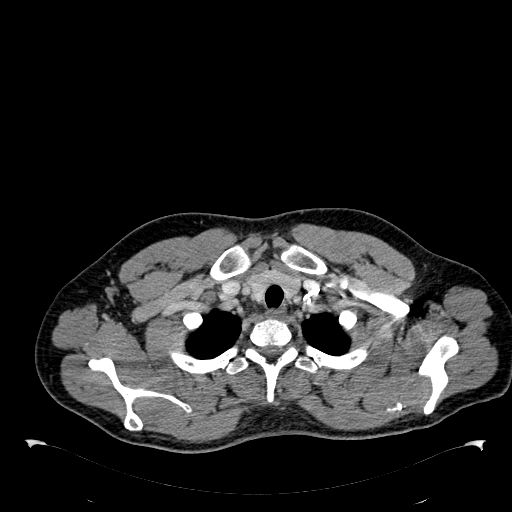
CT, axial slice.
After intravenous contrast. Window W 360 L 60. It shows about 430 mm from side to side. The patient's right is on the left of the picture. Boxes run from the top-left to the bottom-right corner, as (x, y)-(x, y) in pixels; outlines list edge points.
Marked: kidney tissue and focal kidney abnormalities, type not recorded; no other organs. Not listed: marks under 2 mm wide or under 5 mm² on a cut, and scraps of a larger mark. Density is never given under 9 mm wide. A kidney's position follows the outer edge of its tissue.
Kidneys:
This slice is about 25 cm above the level of the kidneys and shows no kidney.